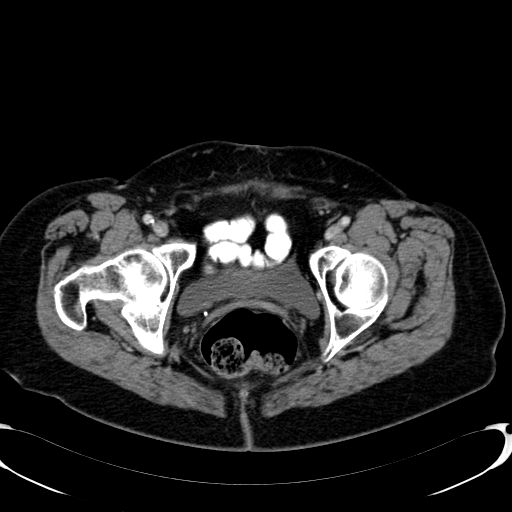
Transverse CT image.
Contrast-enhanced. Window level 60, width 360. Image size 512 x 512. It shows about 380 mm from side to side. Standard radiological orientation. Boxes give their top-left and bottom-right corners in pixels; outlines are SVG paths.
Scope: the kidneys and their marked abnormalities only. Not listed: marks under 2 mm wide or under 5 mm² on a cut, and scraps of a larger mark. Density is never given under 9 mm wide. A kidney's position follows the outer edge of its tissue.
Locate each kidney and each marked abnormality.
This slice is roughly 15 cm below the level of the kidneys and shows no kidney.